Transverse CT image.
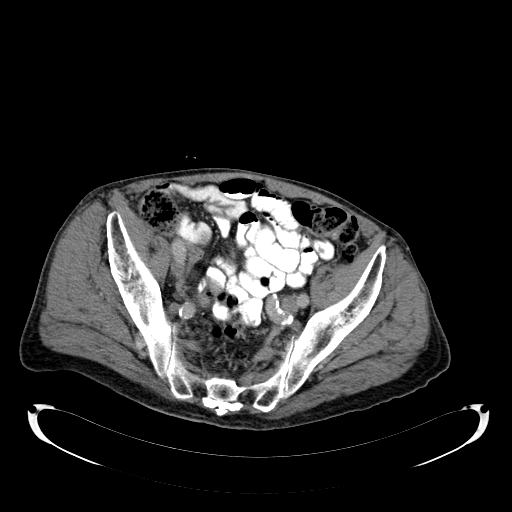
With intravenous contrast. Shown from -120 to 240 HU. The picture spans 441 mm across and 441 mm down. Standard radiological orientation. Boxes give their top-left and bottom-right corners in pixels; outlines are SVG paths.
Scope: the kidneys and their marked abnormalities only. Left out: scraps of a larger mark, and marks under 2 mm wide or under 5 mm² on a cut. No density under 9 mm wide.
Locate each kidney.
The slice lies below the level of the kidneys, by about 7 cm; no kidney tissue is cut.
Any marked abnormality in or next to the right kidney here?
No.
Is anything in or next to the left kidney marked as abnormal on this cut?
No.